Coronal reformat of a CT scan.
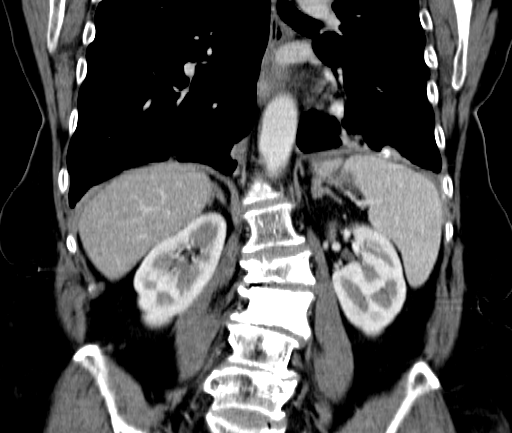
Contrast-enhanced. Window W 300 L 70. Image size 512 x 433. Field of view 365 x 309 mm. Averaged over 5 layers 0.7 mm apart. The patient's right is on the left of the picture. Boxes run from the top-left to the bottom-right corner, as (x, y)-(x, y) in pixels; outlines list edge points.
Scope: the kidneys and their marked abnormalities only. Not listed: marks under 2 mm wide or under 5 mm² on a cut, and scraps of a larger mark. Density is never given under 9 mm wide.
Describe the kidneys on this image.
Right kidney tissue: outline (209, 213) (218, 214) (223, 218) (226, 223) (226, 239) (212, 278) (201, 296) (186, 311) (175, 316) (172, 320) (165, 324) (150, 324) (144, 319) (142, 309) (139, 306) (139, 297) (134, 287) (137, 270) (154, 246) (162, 240) (175, 234) (191, 221). Left kidney tissue: outline (356, 226) (370, 227) (383, 234) (390, 241) (400, 259) (401, 267) (403, 269) (404, 280) (406, 283) (406, 295) (404, 304) (400, 312) (382, 332) (375, 336) (366, 334) (360, 328) (355, 326) (346, 317) (334, 289) (333, 278) (335, 270) (347, 265) (352, 261) (361, 260) (363, 254) (362, 247) (359, 241) (354, 239) (353, 228).
No focal abnormality is marked in the left kidney on this image.